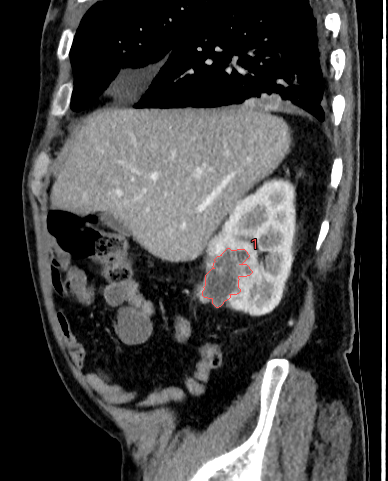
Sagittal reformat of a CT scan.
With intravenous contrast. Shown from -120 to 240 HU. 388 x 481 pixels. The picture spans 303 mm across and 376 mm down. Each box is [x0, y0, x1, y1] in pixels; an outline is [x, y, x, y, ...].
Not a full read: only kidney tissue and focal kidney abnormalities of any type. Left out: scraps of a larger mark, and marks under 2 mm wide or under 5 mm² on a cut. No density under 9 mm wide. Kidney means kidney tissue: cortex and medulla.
Right kidney tissue: in two parts, [197, 275, 216, 305] and outline [271, 180, 285, 180, 294, 187, 295, 238, 292, 248, 292, 265, 285, 282, 284, 291, 279, 304, 270, 313, 261, 316, 252, 316, 241, 310, 231, 307, 225, 300, 229, 297, 229, 293, 235, 293, 239, 291, 237, 288, 237, 275, 249, 274, 251, 272, 246, 266, 238, 265, 248, 256, 246, 253, 244, 251, 231, 252, 228, 250, 222, 257, 217, 259, 217, 262, 215, 264, 216, 270, 213, 270, 206, 276, 205, 263, 208, 252, 208, 246, 210, 242, 220, 232, 235, 206, 248, 195, 256, 191, 263, 184].
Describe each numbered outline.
1. 48 by 29 mm lesion of the right kidney, anterior lower pole, about 35 HU inside, lower than the kidney tissue beside it (about 140 HU).